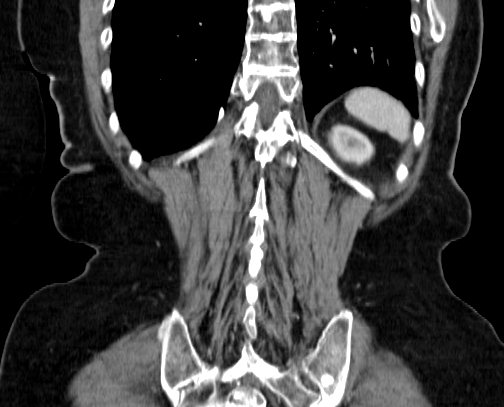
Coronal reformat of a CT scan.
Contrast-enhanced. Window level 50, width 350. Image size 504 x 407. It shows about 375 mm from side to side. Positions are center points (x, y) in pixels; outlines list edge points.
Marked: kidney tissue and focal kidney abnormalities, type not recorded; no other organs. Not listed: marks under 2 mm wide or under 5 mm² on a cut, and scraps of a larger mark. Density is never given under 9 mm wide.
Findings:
The right kidney is not seen on this cut. Left kidney tissue: outline (339, 126) (350, 127) (362, 133) (369, 139) (374, 148) (374, 153) (372, 157) (368, 158) (362, 165) (357, 166) (352, 163) (344, 161) (334, 149) (330, 141) (330, 134) (335, 128).
The left kidney shows no marked lesion here.